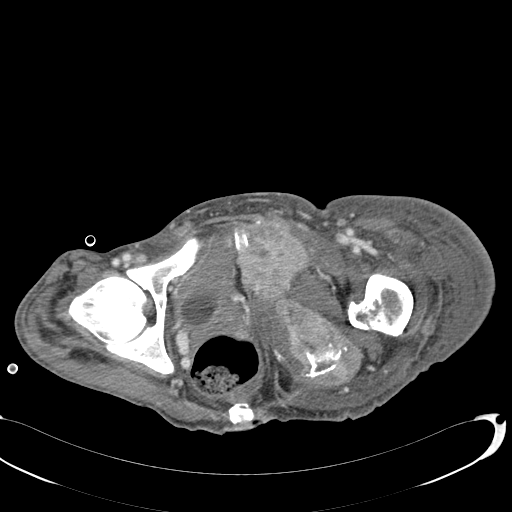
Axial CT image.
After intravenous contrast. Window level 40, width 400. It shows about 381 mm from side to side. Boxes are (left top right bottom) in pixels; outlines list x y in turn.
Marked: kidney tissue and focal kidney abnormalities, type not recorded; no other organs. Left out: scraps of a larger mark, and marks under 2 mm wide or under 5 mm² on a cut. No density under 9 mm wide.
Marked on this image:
No kidney is on this slice, which lies about 13 cm below the level of the kidney.